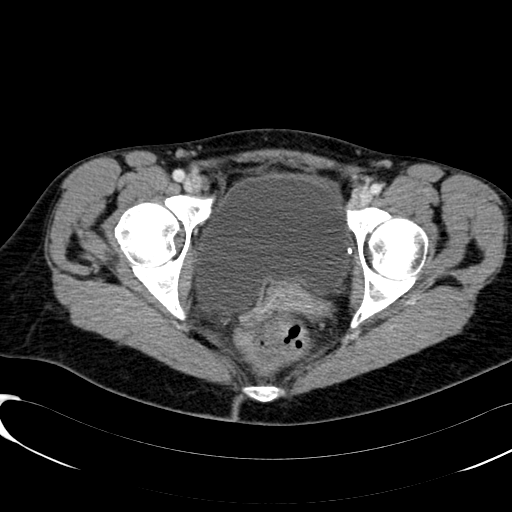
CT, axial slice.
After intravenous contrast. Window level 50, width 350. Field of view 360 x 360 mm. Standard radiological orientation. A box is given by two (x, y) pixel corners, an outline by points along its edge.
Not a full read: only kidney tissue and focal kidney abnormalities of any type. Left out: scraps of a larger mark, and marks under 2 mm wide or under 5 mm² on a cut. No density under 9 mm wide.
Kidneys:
The slice lies below the level of the kidneys, by roughly 16 cm; no kidney tissue is cut.